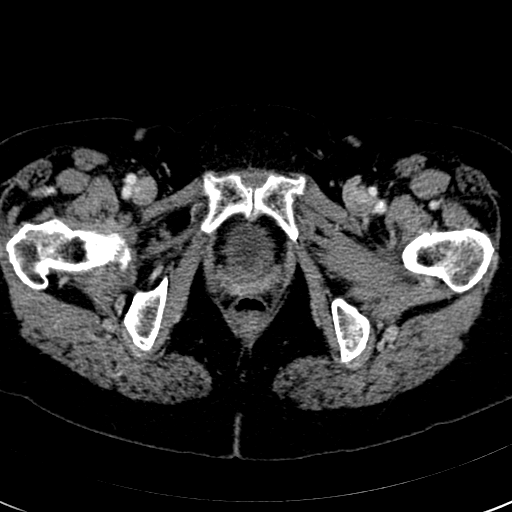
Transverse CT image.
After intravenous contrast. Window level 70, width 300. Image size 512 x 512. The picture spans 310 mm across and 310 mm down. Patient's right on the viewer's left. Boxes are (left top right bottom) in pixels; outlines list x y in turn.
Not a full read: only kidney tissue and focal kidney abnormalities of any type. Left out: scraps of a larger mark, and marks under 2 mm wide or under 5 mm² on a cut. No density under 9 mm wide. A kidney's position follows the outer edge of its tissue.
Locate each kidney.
The slice lies below the level of the kidneys, by roughly 23 cm; no kidney tissue is cut.
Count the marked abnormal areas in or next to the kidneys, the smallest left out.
None.